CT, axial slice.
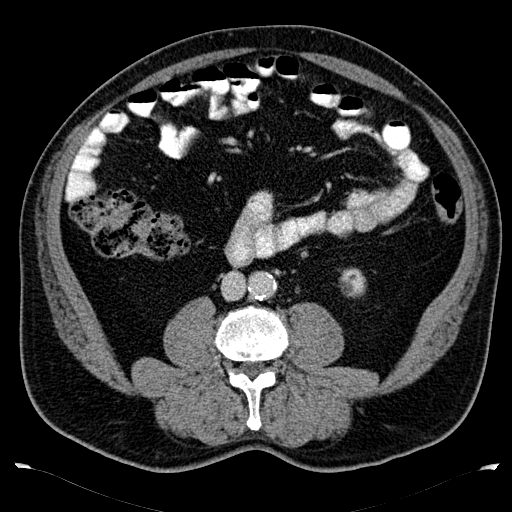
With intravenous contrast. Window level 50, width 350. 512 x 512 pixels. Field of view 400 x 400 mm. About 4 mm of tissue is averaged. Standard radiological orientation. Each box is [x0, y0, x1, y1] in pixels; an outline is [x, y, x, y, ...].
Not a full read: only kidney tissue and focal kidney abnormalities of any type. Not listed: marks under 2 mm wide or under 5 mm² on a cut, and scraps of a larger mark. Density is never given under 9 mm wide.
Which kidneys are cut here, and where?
No right kidney on this image. Left kidney tissue: outline [347, 269, 360, 270, 362, 274, 364, 275, 365, 278, 365, 292, 361, 294, 360, 296, 350, 296, 354, 291, 354, 284, 352, 281, 356, 279, 357, 276, 354, 274, 351, 275, 349, 278, 350, 281, 346, 281, 342, 279, 343, 271]; the slice crosses its lower pole.
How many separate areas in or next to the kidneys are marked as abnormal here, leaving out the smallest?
Two.
The left kidney has a focal abnormality of 14 mm, at [339, 278, 355, 296]; mean about 10 HU, hypodense to the adjacent parenchyma (100 HU).
The left kidney has a focal abnormality of 6 mm, at [348, 273, 358, 282].